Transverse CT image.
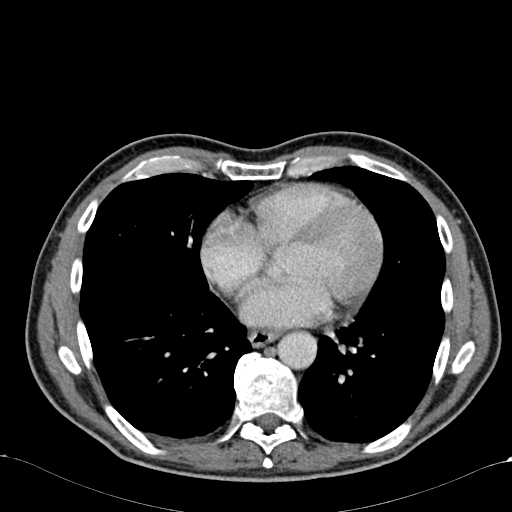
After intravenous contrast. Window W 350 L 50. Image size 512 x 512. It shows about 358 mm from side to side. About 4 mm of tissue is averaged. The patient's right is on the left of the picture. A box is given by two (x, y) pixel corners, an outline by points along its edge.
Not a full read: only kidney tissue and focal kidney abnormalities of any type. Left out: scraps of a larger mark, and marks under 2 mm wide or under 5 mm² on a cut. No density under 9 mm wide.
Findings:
The slice lies above the level of the kidney, by roughly 10 cm; no kidney tissue is cut.